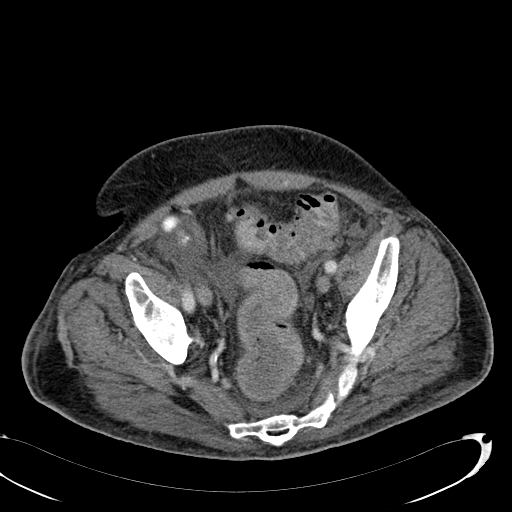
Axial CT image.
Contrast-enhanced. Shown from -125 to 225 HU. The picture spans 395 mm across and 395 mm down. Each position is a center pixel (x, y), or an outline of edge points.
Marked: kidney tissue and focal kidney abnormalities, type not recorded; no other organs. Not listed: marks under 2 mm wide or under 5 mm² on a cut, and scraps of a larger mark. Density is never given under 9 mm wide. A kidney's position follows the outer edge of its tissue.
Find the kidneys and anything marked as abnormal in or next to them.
No kidney is on this slice, which lies roughly 8 cm below the level of the kidneys.